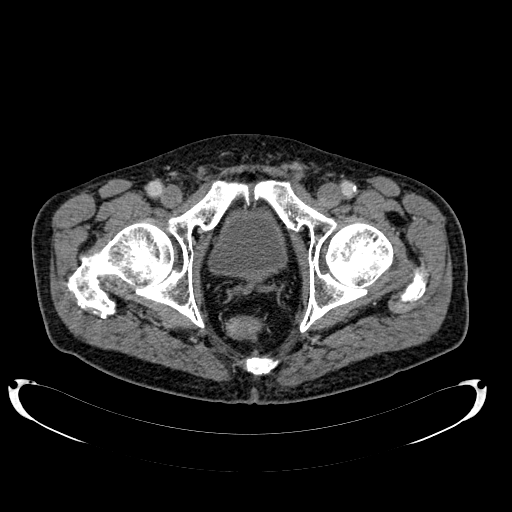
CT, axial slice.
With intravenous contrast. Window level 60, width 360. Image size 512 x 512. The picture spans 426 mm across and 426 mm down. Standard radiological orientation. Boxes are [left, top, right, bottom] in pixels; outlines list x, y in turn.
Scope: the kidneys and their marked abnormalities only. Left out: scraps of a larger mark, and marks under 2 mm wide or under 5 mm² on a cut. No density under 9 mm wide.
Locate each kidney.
The slice lies below the level of the kidneys, by about 17 cm; no kidney tissue is cut.
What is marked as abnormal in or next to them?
None.